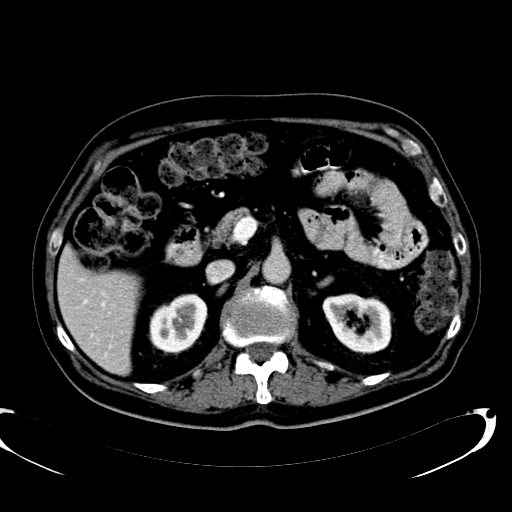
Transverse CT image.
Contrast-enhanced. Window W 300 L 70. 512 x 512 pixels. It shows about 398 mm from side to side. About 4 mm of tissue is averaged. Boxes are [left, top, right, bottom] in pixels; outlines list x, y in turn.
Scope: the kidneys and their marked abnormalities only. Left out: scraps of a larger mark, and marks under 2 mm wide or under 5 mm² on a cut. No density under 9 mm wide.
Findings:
Right kidney tissue: [148, 293, 209, 355]; the slice crosses its upper pole. The left renal parenchyma is at [321, 292, 393, 355].
No focal abnormality is marked in either kidney on this image.